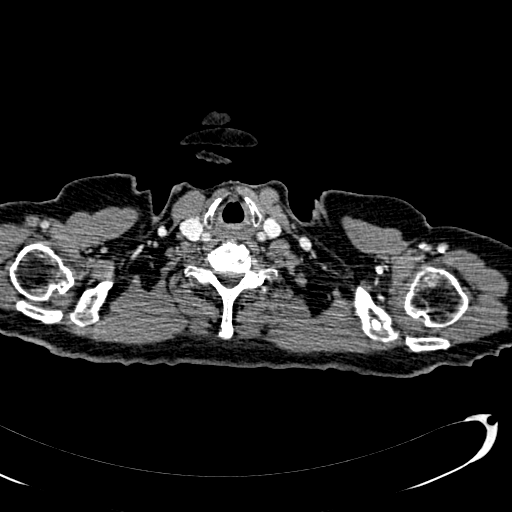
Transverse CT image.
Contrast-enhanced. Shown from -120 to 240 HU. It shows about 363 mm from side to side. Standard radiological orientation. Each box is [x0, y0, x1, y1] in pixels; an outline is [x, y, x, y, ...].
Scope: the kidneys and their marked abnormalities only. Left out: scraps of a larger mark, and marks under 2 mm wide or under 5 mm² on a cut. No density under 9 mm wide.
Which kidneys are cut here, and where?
This slice is roughly 28 cm above the level of the kidneys and shows no kidney.
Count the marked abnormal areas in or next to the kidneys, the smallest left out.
None.